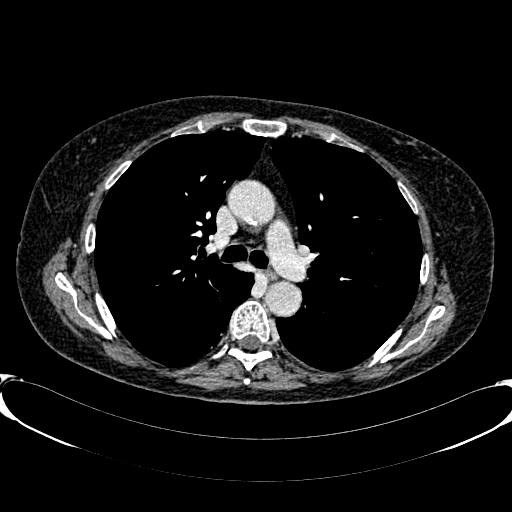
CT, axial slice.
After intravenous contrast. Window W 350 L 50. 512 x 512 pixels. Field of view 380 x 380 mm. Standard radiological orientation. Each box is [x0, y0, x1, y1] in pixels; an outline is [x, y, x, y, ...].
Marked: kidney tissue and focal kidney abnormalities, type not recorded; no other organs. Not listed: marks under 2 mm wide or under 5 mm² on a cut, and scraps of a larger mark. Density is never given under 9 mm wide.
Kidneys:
This slice is roughly 20 cm above the level of the kidney and shows no kidney.